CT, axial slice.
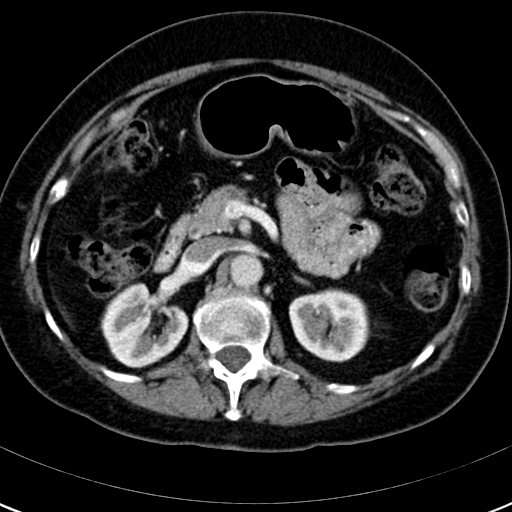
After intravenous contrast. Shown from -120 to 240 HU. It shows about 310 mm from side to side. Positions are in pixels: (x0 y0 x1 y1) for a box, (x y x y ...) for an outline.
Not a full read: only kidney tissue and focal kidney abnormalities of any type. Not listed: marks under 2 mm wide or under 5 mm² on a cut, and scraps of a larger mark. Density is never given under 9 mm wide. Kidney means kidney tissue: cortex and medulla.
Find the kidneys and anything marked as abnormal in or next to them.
Right kidney (101 283 191 369). The left renal parenchyma is at (287 288 369 364).
No focal abnormality is marked in either kidney on this image.